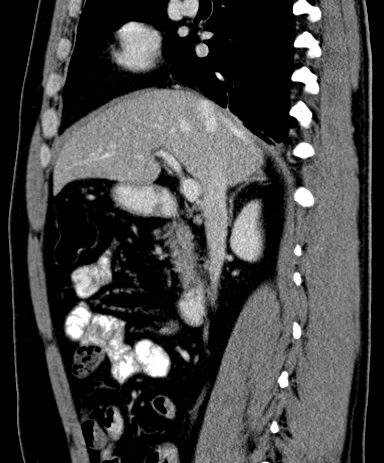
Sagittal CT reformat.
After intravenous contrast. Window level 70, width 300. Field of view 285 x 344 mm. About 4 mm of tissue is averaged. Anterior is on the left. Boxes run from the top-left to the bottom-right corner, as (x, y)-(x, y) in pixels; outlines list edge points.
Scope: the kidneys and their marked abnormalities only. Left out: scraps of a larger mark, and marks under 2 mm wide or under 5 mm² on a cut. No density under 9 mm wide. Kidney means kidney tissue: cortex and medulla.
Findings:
The right renal parenchyma is at (228, 200)-(264, 262).
No focal abnormality is marked in the right kidney on this image.